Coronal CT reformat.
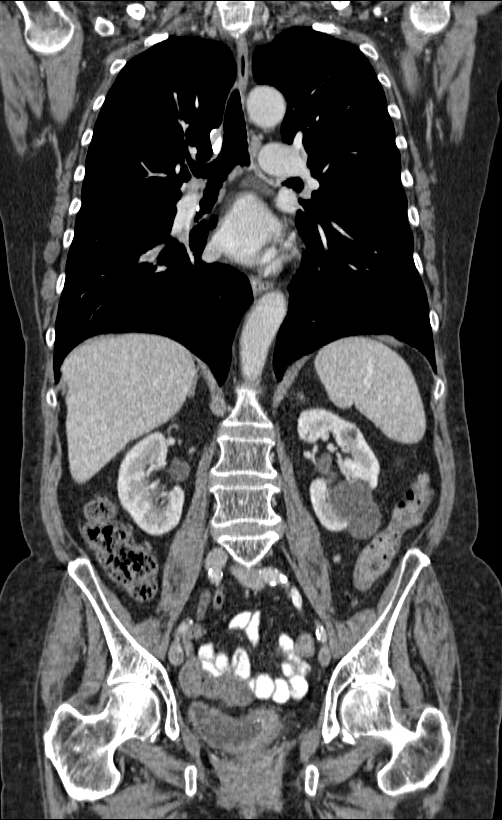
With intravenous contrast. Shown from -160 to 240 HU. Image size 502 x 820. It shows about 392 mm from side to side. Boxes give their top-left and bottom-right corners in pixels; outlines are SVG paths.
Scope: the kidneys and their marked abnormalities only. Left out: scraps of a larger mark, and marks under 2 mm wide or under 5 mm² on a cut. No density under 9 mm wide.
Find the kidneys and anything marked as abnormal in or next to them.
Right kidney tissue: outline M156 432L164 434L167 440L166 460L163 461L160 465L154 467L150 471L145 472L152 473L149 478V485L152 488H156L155 502L158 504L163 503L165 501L167 494L175 486H179L184 492L183 508L181 510L179 522L175 528H173L163 536H152L138 526L132 516L128 513L121 503L119 489L117 487L120 468L126 454L143 438H145L149 434H154Z. Left kidney tissue: in two parts, outline M312 409L330 411L334 415H338L340 418L348 422H352L355 428L349 429L346 432L347 434L353 440L356 438L357 430L361 431L364 440L370 446L372 452L375 454L376 458L379 461V478L374 489L365 480H356L354 482H348L344 474V459L346 457H349L350 456L346 453L344 449H340L333 434L330 433L327 435L326 438H318L315 442H304L299 437V417L303 411H310Z and outline M316 480H324L330 488L334 486L333 490L328 491L331 492L330 494V496L332 498L330 501L331 504L335 507L336 510L335 511L346 519L347 528L340 530L338 532L325 528L316 515L311 501V488L313 482Z.
Focal abnormality of the left kidney, lateral lower pole, 50 mm, outline M354 480H367L369 482L372 488V500L374 501L380 514V524L376 532L370 538H366L364 540H355L351 533L347 530L346 520L335 512V508L330 504L331 498L329 497L331 493L327 490L333 489L340 482H352Z; attenuation near 10 HU, near water density. 10 mm focal abnormality of the left kidney, lateral part, at x1=345 y1=427 x2=359 y2=441; average density 0 HU, darker than the nearby kidney tissue (about 125 HU).
The right kidney shows no marked focal abnormality here.
Summary: two marked focal abnormalities, the largest 50 mm on the left.